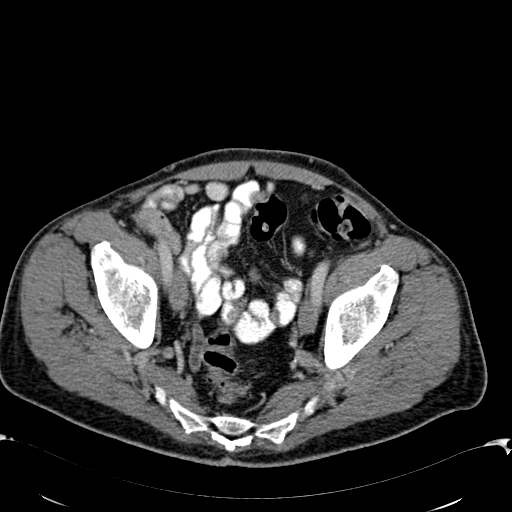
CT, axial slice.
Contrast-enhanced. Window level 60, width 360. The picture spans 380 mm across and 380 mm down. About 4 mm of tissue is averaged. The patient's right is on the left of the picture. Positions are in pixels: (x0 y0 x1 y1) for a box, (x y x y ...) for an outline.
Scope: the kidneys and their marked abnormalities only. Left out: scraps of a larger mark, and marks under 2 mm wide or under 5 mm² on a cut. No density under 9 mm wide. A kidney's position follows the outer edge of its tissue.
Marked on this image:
No kidney is on this slice, which lies about 6 cm below the level of the kidneys.